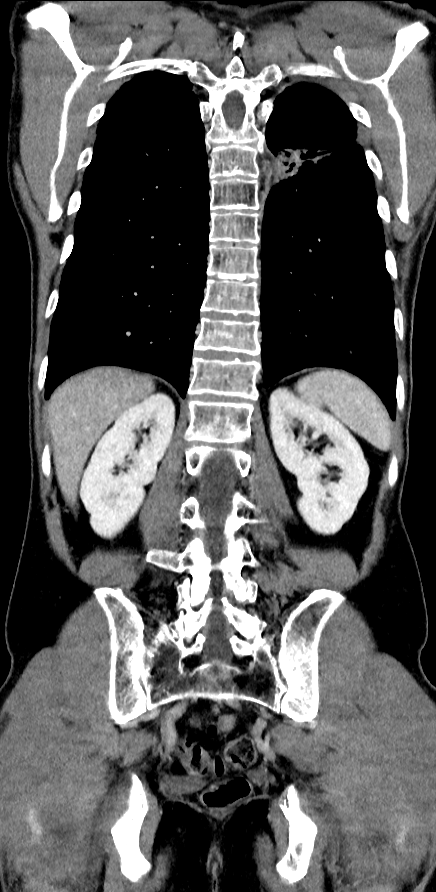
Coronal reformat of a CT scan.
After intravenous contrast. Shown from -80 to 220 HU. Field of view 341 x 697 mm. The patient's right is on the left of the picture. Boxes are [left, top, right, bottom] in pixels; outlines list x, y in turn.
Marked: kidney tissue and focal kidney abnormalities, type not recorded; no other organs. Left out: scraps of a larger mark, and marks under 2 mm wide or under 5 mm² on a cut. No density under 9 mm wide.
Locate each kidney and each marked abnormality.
Right kidney tissue: outline [156, 393, 163, 393, 168, 396, 171, 399, 175, 410, 175, 425, 172, 429, 170, 443, 163, 457, 159, 459, 156, 463, 156, 474, 153, 480, 144, 486, 146, 496, 133, 516, 124, 526, 116, 532, 107, 536, 100, 535, 95, 531, 91, 525, 90, 514, 85, 508, 85, 505, 80, 496, 82, 478, 91, 462, 91, 458, 101, 439, 116, 421, 124, 413, 136, 405, 140, 404, 146, 398]. Left kidney tissue: outline [279, 389, 288, 390, 297, 399, 316, 410, 320, 410, 327, 413, 341, 424, 353, 437, 359, 446, 363, 454, 364, 460, 368, 464, 370, 469, 366, 488, 357, 501, 352, 517, 334, 533, 322, 533, 313, 528, 307, 522, 301, 512, 299, 503, 302, 500, 303, 493, 299, 488, 297, 478, 287, 469, 276, 453, 276, 446, 269, 418, 270, 398, 273, 393].
No focal abnormality is recorded in either kidney on this cut.